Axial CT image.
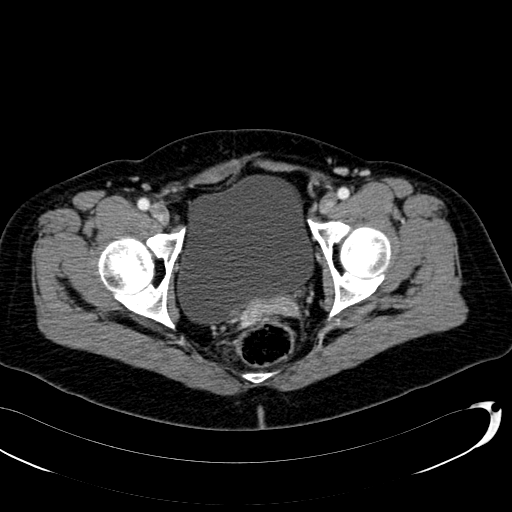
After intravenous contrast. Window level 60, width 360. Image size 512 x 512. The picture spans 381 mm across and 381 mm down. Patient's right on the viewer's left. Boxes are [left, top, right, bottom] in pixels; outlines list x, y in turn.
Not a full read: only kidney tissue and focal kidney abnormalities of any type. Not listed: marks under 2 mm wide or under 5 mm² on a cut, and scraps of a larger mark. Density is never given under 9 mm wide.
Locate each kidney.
This slice is about 14 cm below the level of the kidneys and shows no kidney.
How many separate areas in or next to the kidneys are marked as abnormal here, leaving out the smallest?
None.